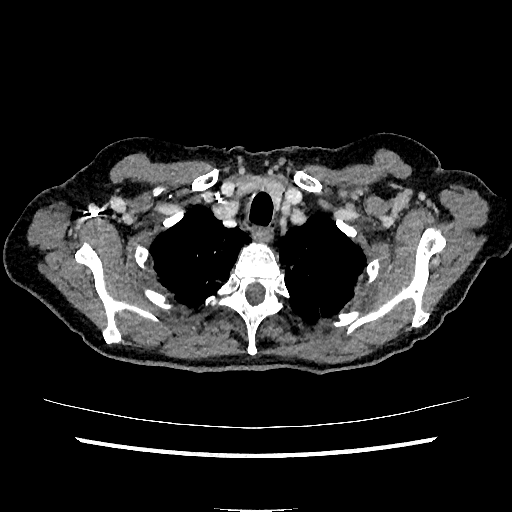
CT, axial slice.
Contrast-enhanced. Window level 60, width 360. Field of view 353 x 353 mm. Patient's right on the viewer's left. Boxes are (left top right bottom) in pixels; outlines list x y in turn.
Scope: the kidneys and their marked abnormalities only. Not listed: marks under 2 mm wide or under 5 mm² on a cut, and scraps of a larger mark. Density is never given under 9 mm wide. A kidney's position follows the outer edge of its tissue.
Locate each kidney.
This slice is about 23 cm above the level of the kidneys and shows no kidney.
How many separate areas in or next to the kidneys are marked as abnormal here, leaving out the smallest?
None.